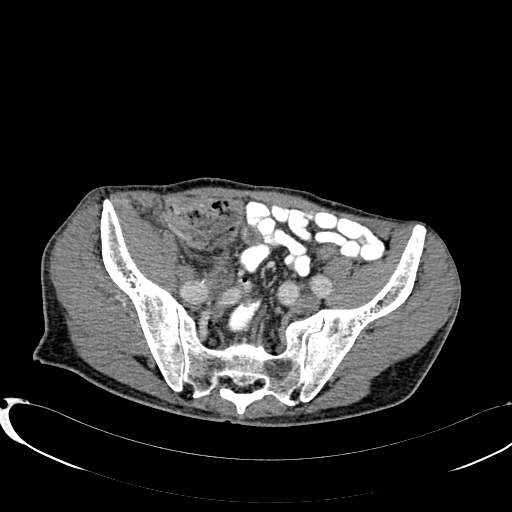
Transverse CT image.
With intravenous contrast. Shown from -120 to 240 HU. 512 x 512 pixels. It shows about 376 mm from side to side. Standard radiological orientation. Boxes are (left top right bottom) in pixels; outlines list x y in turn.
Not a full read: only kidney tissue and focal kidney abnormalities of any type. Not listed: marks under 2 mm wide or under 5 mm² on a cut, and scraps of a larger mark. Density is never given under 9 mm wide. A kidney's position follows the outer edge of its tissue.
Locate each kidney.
This slice is about 11 cm below the level of the kidneys and shows no kidney.
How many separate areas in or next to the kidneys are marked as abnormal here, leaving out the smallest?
None.